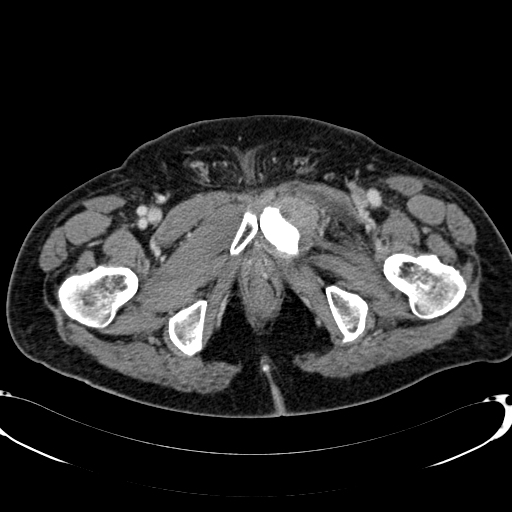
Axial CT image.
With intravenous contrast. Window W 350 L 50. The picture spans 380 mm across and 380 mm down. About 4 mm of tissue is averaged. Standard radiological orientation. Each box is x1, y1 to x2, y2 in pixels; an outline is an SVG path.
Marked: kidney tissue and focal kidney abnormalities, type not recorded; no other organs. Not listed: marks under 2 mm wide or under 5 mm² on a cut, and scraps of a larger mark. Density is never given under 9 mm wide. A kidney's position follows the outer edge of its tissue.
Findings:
No kidney is on this slice, which lies about 21 cm below the level of the kidneys.